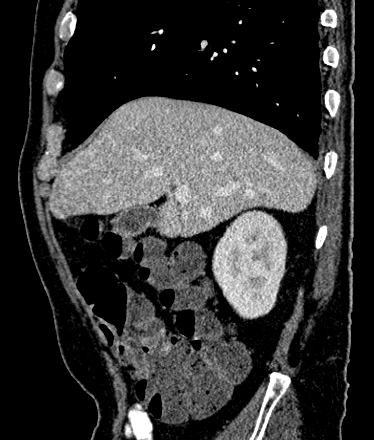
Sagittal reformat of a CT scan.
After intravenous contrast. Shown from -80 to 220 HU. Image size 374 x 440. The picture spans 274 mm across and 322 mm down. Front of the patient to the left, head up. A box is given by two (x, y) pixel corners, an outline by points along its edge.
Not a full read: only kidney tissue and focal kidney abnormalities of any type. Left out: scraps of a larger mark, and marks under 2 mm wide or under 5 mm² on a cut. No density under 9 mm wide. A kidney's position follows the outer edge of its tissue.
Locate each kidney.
Right kidney tissue: (210, 209)-(289, 321).
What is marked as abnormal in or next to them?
None to list on this cut.